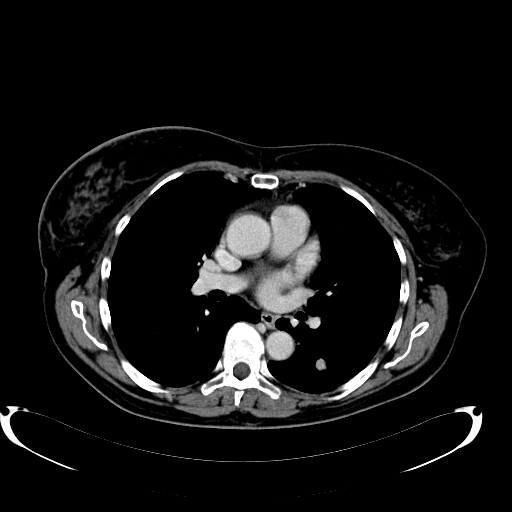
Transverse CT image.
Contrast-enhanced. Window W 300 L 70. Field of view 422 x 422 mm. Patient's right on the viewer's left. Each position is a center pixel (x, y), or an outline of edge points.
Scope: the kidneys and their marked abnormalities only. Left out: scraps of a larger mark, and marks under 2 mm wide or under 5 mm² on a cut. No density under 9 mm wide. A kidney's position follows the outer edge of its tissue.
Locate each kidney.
No kidney is on this slice, which lies about 12 cm above the level of the kidneys.
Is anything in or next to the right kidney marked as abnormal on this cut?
No.
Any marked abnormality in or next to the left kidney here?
No.